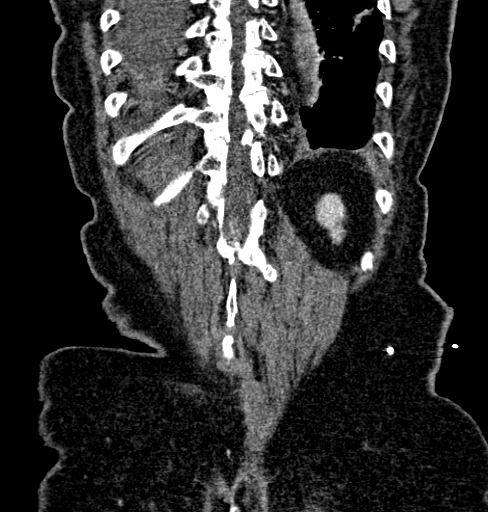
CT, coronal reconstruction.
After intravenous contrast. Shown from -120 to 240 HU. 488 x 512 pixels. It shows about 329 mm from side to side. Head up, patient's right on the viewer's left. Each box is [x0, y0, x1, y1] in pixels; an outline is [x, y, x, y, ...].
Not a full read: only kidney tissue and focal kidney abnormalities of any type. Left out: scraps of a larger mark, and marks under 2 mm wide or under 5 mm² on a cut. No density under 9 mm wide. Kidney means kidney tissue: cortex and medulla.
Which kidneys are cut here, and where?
No right kidney on this image. The left renal parenchyma is at [316, 192, 346, 242].
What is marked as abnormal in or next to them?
No abnormality is recorded in the left kidney on this cut.